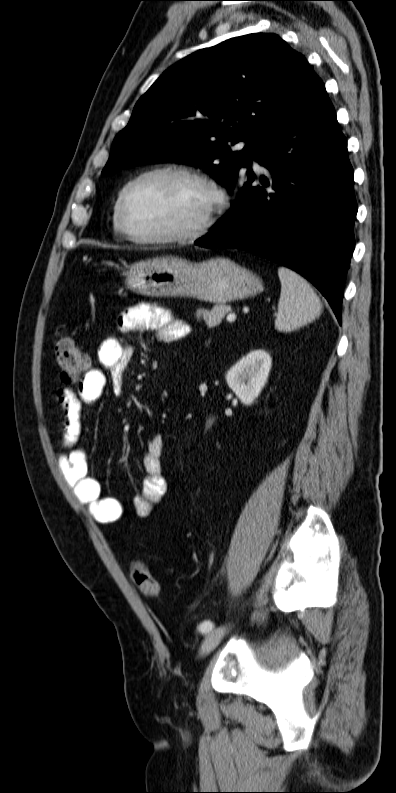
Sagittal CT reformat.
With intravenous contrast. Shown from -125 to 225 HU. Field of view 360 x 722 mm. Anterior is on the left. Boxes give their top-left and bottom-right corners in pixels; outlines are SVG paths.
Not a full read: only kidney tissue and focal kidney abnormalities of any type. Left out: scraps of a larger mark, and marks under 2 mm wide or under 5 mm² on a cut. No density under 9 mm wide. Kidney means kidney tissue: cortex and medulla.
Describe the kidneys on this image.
Left kidney tissue: x1=224 y1=347 x2=274 y2=407.